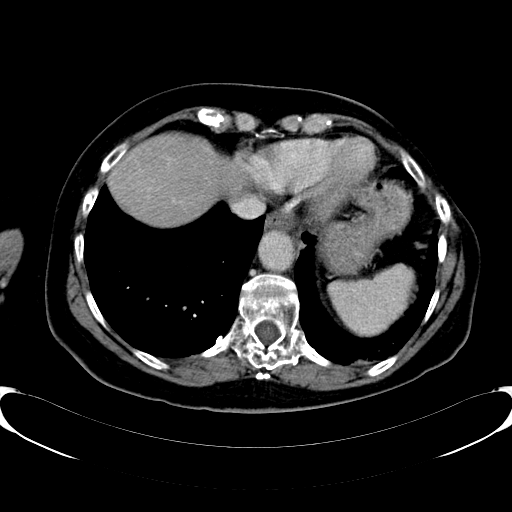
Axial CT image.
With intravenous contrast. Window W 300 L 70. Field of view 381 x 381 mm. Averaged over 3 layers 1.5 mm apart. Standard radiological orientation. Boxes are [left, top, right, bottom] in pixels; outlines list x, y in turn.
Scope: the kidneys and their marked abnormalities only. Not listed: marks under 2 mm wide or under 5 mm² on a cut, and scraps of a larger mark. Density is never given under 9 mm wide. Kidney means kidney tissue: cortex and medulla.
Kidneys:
The slice lies above the level of the kidneys, by less than 3 cm; no kidney tissue is cut.